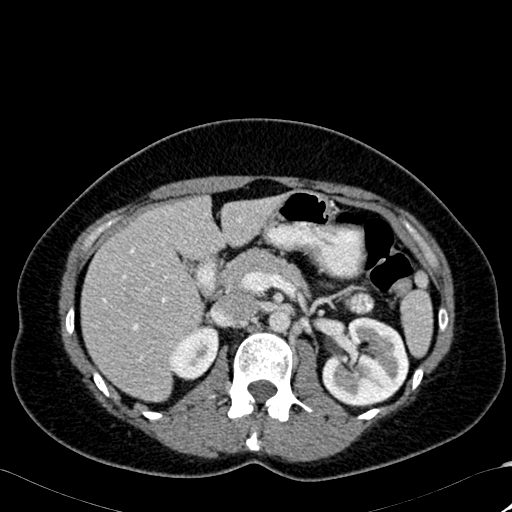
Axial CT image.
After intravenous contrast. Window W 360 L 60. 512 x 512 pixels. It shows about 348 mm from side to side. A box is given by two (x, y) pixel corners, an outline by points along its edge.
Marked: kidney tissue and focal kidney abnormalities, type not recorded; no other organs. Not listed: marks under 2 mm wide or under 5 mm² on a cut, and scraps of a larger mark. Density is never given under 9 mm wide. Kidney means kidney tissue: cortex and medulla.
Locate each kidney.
Right kidney (167, 326)-(221, 381); the slice crosses its upper third. The left renal parenchyma is at (321, 316)-(411, 407), at the level of its middle third.
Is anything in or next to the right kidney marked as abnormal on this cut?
No. The right kidney shows no marked abnormality here.
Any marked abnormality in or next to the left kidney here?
No. The left kidney shows no marked abnormality here.